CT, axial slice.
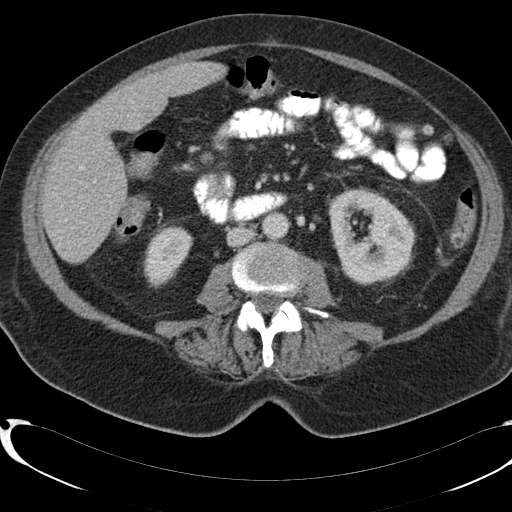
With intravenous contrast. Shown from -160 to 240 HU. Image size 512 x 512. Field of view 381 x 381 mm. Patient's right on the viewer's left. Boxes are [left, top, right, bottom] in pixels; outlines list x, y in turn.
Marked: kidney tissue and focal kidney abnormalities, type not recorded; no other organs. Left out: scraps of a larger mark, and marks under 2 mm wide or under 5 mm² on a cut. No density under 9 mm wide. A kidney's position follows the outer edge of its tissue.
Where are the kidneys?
Right kidney tissue: outline [169, 227, 180, 227, 187, 231, 192, 237, 192, 246, 189, 250, 187, 257, 181, 264, 179, 270, 173, 276, 173, 278, 163, 285, 153, 286, 145, 275, 146, 251, 148, 250, 149, 243, 152, 239, 160, 231], at the level of its lower pole. Left kidney tissue: outline [352, 189, 361, 189, 362, 191, 372, 192, 373, 194, 382, 196, 383, 198, 387, 199, 393, 206, 395, 206, 402, 212, 404, 217, 409, 220, 414, 228, 415, 241, 413, 249, 411, 250, 410, 263, 402, 273, 392, 278, 391, 280, 379, 281, 370, 285, 359, 284, 358, 282, 351, 280, 341, 269, 340, 258, 337, 254, 335, 243, 333, 242, 331, 215, 329, 214, 329, 208, 331, 207, 331, 202, 333, 199, 343, 194, 344, 192, 351, 191].
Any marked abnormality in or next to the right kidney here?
No. No abnormality is recorded in the right kidney on this cut.
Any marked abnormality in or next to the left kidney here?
None to list on this cut.